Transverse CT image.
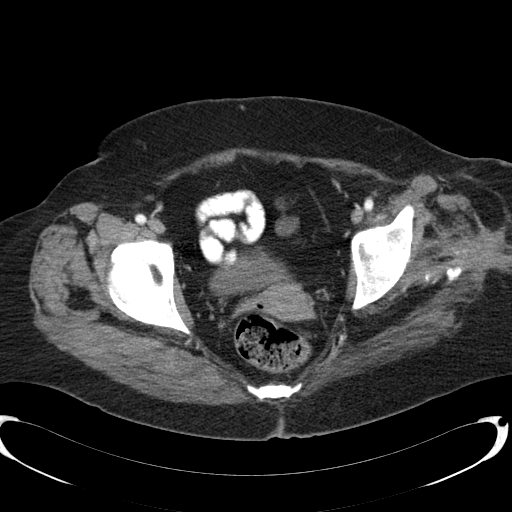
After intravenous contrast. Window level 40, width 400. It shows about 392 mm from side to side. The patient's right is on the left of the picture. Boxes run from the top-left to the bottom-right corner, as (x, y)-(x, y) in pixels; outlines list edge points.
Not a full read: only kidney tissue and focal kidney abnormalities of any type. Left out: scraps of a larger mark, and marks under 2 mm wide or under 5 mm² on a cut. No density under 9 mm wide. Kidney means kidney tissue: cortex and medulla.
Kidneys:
No kidney is on this slice, which lies about 17 cm below the level of the kidneys.